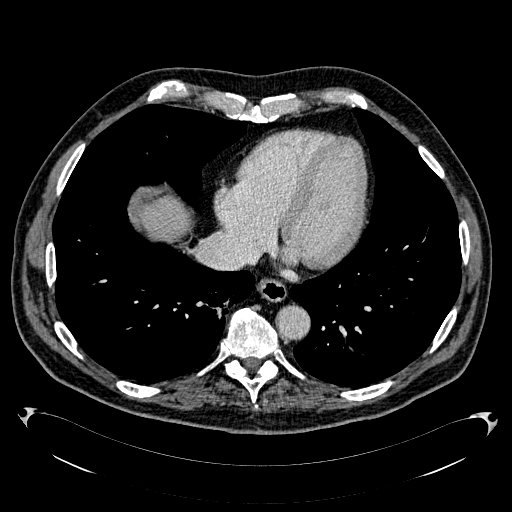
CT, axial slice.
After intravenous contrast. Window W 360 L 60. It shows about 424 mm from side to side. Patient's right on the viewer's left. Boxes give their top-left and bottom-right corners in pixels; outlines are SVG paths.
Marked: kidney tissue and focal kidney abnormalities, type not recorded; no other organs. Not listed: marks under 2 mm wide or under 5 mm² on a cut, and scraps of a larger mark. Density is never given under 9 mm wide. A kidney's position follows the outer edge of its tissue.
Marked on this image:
The slice lies above the level of the kidney, by about 8 cm; no kidney tissue is cut.